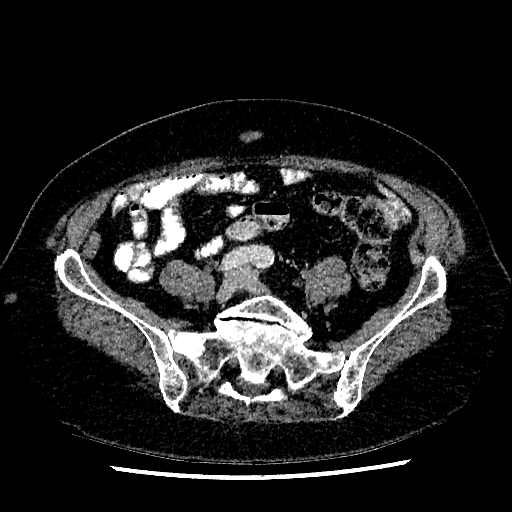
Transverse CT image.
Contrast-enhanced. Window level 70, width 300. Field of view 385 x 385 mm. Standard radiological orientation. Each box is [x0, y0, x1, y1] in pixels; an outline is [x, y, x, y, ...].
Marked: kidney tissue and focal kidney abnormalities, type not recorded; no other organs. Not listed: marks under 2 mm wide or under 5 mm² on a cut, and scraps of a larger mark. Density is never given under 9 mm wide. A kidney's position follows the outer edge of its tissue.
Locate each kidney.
No kidney is on this slice, which lies roughly 6 cm below the level of the kidneys.
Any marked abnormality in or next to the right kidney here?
No.
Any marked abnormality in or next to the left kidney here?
No.